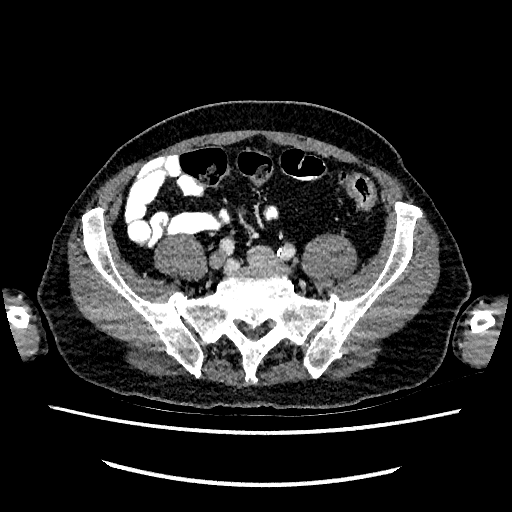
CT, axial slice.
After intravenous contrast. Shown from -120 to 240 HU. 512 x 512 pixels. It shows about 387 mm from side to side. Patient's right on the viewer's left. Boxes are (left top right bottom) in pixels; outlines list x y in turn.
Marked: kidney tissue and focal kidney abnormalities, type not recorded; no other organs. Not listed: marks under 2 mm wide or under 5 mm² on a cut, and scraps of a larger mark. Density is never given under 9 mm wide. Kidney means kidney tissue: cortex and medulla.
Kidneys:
The slice lies below the level of the kidney, by about 9 cm; no kidney tissue is cut.